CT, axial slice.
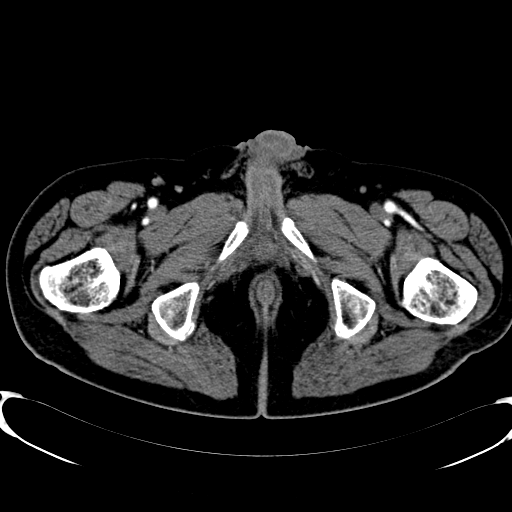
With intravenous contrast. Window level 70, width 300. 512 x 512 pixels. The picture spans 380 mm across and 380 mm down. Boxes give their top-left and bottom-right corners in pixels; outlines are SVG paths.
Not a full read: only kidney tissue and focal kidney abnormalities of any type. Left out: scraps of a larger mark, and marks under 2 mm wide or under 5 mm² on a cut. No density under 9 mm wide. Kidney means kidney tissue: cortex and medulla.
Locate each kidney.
This slice is about 24 cm below the level of the kidneys and shows no kidney.
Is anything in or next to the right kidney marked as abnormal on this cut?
No.
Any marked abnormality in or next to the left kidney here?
No.